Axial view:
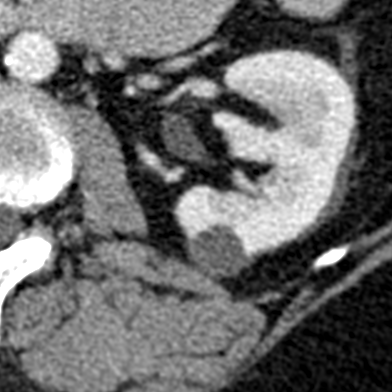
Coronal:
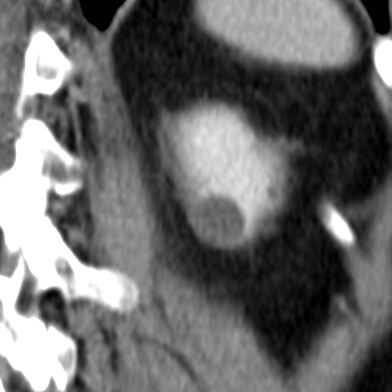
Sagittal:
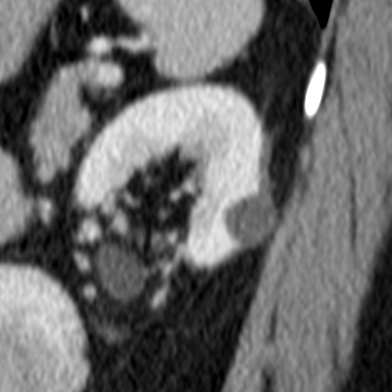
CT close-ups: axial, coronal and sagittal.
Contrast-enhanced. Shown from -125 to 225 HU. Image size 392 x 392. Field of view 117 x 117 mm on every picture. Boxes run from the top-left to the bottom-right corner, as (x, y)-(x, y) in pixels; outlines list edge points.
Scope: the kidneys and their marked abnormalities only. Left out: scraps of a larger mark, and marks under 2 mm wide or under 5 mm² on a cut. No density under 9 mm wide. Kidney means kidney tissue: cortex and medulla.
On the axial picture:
Left kidney tissue: outline (271, 51) (300, 51) (306, 56) (313, 56) (316, 59) (327, 62) (337, 72) (337, 75) (344, 79) (344, 84) (354, 99) (354, 121) (352, 123) (352, 133) (347, 138) (347, 145) (344, 149) (342, 160) (334, 171) (332, 190) (319, 216) (299, 236) (296, 236) (291, 241) (278, 244) (257, 258) (249, 260) (242, 248) (242, 243) (235, 236) (234, 232) (223, 224) (216, 224) (201, 231) (196, 236) (187, 237) (187, 228) (180, 221) (177, 207) (180, 199) (195, 189) (204, 187) (219, 191) (233, 191) (238, 186) (245, 186) (255, 181) (272, 167) (267, 161) (262, 161) (255, 156) (250, 159) (241, 159) (230, 149) (229, 134) (235, 124) (248, 121) (256, 126) (273, 126) (274, 115) (255, 99) (233, 94) (227, 83) (227, 74) (240, 59) (265, 56), cut through its mid portion.
- The left kidney has a focal abnormality of 21 x 16 mm, posteromedial part, at (183, 222)-(254, 281); about 20 HU inside, close to water in density.
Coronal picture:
Left kidney tissue: outline (201, 108) (224, 108) (239, 115) (268, 150) (275, 155) (278, 162) (278, 186) (272, 188) (269, 192) (270, 196) (275, 200) (275, 206) (253, 240) (241, 248) (238, 245) (244, 237) (245, 216) (233, 199) (227, 198) (220, 193) (211, 193) (203, 198) (189, 198) (186, 194) (185, 179) (187, 174) (180, 155) (178, 130) (189, 114).
20 x 16 mm focal abnormality of the left kidney, at (182, 191)-(248, 250).
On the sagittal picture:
Left kidney tissue: outline (205, 83) (218, 84) (234, 92) (241, 93) (261, 120) (269, 149) (269, 186) (273, 195) (271, 199) (258, 192) (251, 193) (234, 203) (227, 210) (225, 222) (228, 231) (236, 240) (236, 251) (232, 257) (212, 267) (196, 264) (185, 253) (189, 221) (196, 202) (199, 185) (198, 165) (192, 157) (177, 151) (161, 154) (142, 168) (119, 195) (101, 204) (94, 206) (83, 205) (79, 202) (78, 196) (79, 175) (92, 144) (107, 126) (120, 113) (126, 110) (129, 104) (142, 102) (146, 98) (160, 93) (174, 92) (196, 84).
- Focal abnormality of the left kidney, posterior part, 19 x 16 mm, at (223, 190)-(280, 254).
Axial (183, 222)-(254, 281), coronal (182, 191)-(248, 250) and sagittal (223, 190)-(280, 254) show the same focal abnormality: left kidney, posteromedial part, at the junction of the mid portion and upper pole, 20 x 16 x 18 mm (transverse x AP x craniocaudal).